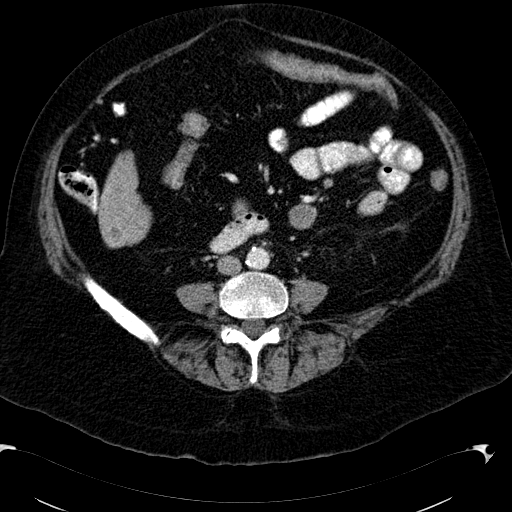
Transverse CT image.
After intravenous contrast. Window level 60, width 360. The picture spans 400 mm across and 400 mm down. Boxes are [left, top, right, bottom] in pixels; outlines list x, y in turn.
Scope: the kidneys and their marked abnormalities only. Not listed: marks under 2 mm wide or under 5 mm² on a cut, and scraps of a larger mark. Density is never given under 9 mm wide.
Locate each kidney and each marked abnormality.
The slice lies below the level of the kidneys, by less than 3 cm; no kidney tissue is cut.